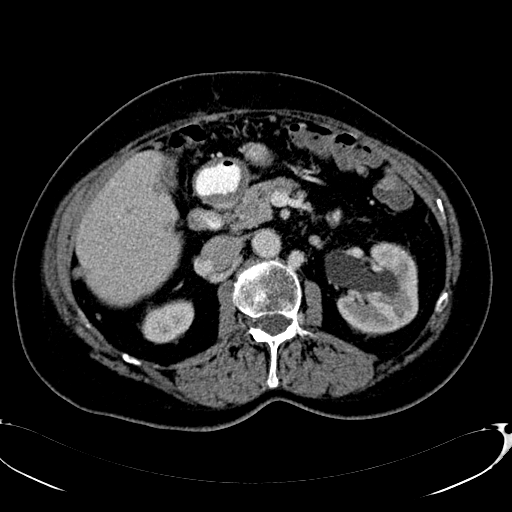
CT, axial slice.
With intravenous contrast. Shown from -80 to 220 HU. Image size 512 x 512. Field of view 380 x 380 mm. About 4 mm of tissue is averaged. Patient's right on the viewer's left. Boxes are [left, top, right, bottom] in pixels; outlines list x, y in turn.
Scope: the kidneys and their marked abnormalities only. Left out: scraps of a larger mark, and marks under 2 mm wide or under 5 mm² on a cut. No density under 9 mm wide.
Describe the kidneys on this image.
Right kidney tissue: [141, 299, 196, 345]. Left kidney [336, 242, 421, 336], at the level of its interpolar region.
No lesion is recorded in either kidney on this cut.